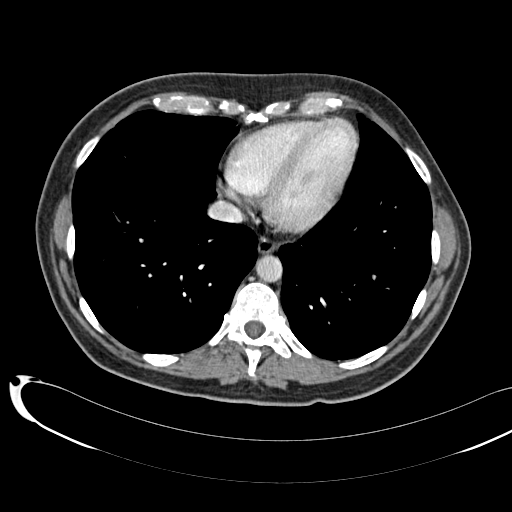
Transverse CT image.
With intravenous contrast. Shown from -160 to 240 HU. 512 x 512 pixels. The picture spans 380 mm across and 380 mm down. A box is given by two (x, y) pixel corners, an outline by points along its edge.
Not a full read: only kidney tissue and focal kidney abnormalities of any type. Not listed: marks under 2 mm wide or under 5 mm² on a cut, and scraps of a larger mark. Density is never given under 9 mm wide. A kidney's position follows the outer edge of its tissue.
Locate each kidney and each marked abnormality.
No kidney is on this slice, which lies roughly 6 cm above the level of the kidneys.